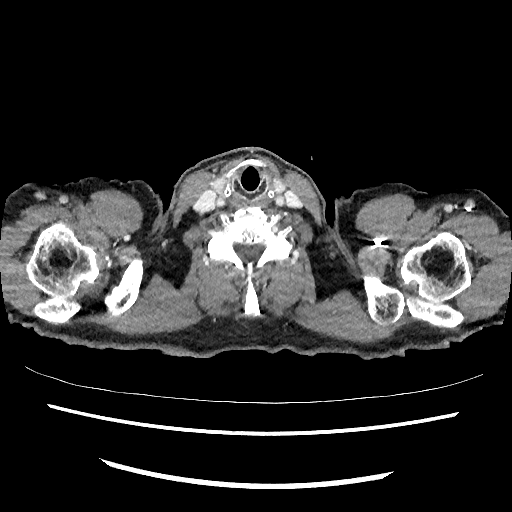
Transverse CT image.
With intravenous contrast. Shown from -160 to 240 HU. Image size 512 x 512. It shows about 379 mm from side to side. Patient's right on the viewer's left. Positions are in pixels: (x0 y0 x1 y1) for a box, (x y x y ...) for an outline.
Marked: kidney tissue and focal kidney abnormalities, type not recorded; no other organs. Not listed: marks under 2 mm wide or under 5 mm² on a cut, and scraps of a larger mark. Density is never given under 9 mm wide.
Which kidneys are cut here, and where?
No kidney is on this slice, which lies roughly 32 cm above the level of the kidneys.
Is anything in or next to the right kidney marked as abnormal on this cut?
No.
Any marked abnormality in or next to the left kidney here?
No.